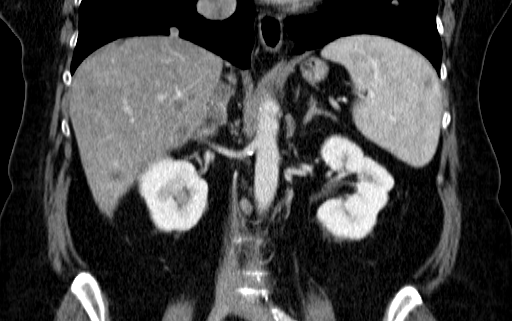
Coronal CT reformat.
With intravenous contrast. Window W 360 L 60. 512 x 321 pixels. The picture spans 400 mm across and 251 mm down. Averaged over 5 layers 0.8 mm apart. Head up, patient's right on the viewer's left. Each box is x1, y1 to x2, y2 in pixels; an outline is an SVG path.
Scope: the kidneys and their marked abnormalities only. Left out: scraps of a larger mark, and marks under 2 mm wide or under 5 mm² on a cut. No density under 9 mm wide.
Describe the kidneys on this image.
Right kidney tissue: x1=139 y1=158 x2=210 y2=234. Left kidney x1=317 y1=134 x2=396 y2=242.
The right kidney shows no marked focal abnormality here.